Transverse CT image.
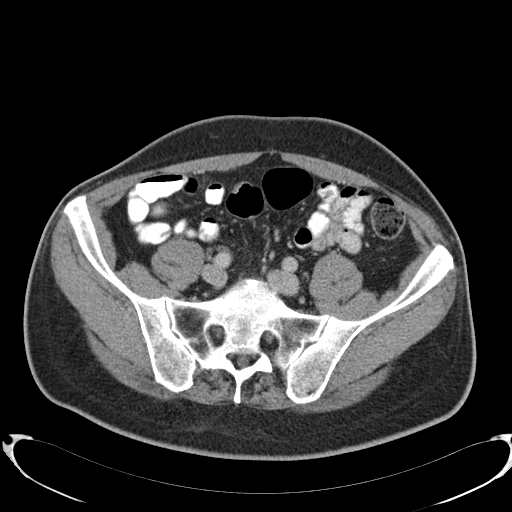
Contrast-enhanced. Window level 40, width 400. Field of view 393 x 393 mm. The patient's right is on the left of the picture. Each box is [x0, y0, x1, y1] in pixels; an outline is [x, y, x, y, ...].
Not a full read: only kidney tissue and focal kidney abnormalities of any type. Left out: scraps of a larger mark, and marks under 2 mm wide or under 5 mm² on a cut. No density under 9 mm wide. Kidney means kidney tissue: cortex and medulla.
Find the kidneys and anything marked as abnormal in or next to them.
The slice lies below the level of the kidneys, by about 7 cm; no kidney tissue is cut.